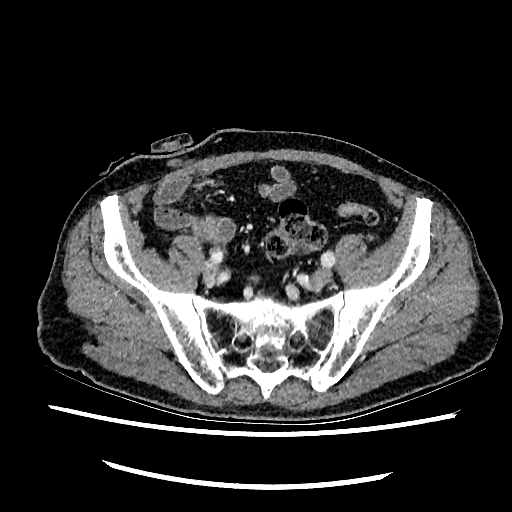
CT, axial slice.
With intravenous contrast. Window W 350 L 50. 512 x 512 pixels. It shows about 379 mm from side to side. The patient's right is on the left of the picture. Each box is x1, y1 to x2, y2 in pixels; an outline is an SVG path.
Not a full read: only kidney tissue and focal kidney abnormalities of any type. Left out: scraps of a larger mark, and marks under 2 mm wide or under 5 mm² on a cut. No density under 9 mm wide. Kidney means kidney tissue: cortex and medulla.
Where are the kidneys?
No kidney is on this slice, which lies roughly 10 cm below the level of the kidneys.
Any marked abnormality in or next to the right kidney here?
No.
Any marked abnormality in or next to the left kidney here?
No.